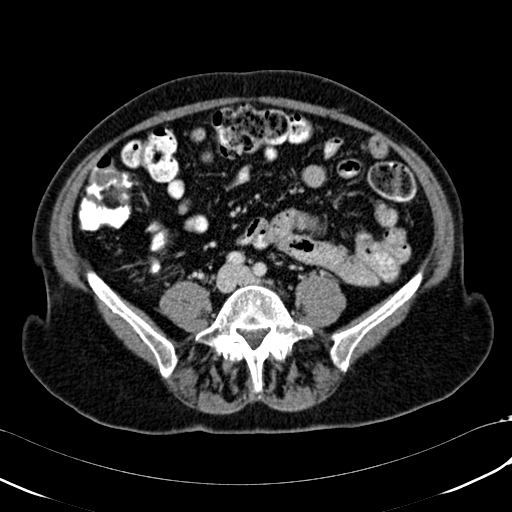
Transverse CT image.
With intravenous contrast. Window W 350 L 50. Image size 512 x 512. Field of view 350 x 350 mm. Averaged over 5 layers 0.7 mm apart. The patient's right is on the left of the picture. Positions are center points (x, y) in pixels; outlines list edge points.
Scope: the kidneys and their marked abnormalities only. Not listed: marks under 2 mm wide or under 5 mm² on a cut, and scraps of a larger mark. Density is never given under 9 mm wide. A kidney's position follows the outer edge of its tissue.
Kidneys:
No kidney is on this slice, which lies roughly 3 cm below the level of the kidneys.